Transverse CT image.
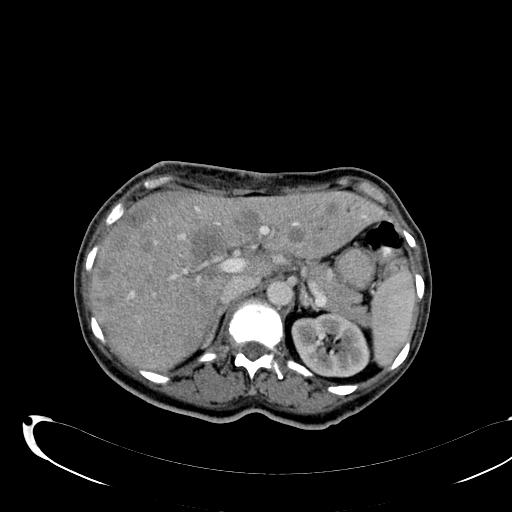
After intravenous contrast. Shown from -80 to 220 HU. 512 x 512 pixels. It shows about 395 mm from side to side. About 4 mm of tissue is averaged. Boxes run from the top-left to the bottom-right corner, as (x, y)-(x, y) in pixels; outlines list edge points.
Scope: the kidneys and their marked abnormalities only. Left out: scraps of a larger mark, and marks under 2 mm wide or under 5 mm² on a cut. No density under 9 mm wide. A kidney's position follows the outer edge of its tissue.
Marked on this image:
No right kidney on this image. Left kidney tissue: outline (333, 313) (344, 316) (354, 324) (363, 335) (365, 342) (368, 346) (369, 360) (366, 367) (362, 371) (350, 376) (323, 376) (312, 371) (301, 358) (292, 336) (292, 327) (298, 321) (317, 320) (318, 318) (324, 315) (330, 315).
No abnormality is recorded in the left kidney on this cut.